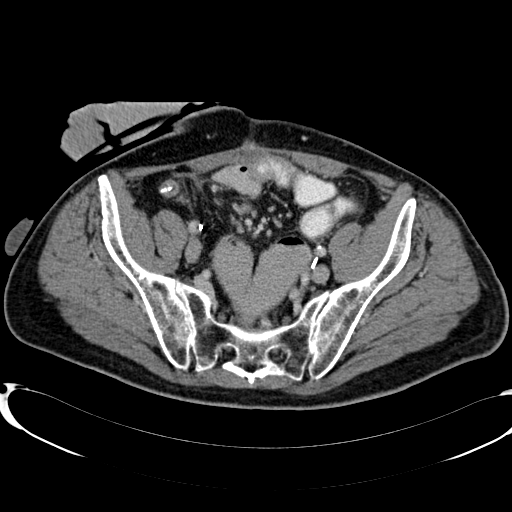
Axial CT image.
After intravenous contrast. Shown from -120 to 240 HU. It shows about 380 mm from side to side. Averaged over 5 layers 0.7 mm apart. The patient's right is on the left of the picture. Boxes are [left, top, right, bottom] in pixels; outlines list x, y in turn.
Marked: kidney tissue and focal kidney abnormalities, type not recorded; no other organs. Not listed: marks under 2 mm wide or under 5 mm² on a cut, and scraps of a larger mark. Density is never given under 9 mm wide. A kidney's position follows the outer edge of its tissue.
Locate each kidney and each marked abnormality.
The slice lies below the level of the kidney, by roughly 7 cm; no kidney tissue is cut.